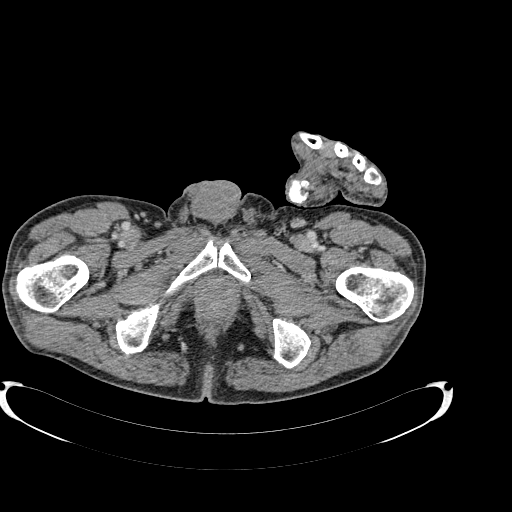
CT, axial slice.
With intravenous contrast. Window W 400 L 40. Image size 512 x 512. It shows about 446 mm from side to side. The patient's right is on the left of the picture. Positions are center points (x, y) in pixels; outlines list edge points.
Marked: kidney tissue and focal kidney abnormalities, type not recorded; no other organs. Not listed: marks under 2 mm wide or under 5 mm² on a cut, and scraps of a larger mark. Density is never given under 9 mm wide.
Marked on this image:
This slice is about 21 cm below the level of the kidneys and shows no kidney.